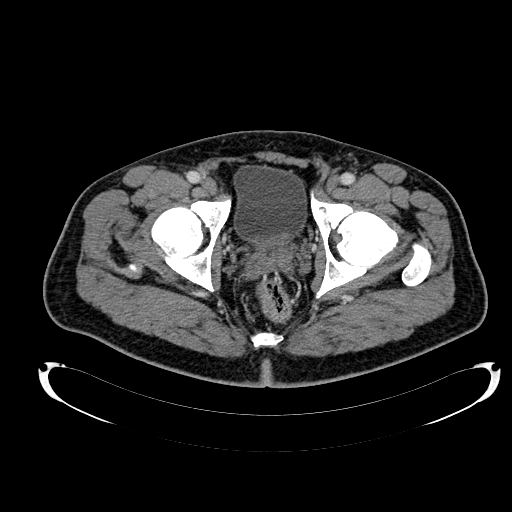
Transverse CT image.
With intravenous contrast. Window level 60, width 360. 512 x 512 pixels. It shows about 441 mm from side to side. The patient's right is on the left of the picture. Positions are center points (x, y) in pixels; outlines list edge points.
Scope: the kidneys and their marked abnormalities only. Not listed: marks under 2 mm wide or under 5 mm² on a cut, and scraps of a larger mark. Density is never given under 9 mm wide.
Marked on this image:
The slice lies below the level of the kidneys, by roughly 16 cm; no kidney tissue is cut.